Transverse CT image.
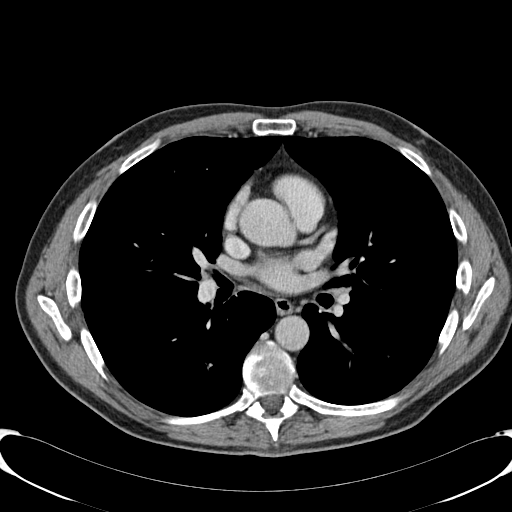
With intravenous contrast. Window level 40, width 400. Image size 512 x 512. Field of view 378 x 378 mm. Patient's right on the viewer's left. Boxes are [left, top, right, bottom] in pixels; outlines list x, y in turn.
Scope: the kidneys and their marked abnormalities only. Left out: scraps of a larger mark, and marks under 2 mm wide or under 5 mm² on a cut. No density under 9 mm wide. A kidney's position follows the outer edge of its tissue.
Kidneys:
This slice is about 15 cm above the level of the kidney and shows no kidney.